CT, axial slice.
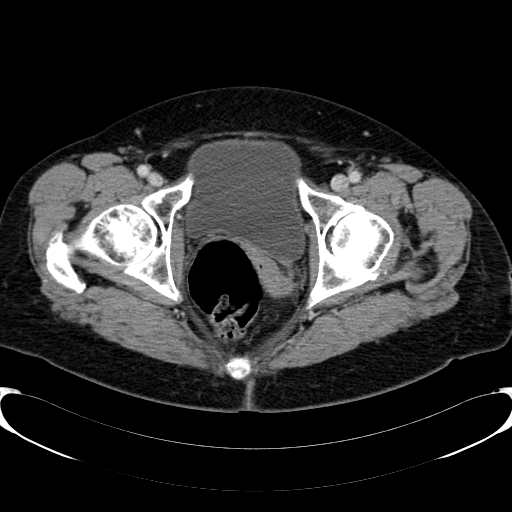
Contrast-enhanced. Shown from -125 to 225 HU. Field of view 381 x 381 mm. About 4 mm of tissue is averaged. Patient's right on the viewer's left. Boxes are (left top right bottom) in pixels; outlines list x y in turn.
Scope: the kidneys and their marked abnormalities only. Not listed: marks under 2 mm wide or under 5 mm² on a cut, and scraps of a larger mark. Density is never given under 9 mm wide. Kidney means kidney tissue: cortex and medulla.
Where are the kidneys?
The slice lies below the level of the kidneys, by about 13 cm; no kidney tissue is cut.
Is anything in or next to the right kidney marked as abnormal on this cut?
No.
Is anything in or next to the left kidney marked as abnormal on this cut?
No.